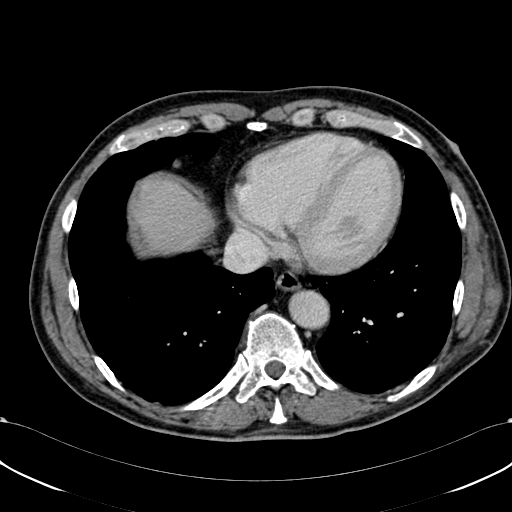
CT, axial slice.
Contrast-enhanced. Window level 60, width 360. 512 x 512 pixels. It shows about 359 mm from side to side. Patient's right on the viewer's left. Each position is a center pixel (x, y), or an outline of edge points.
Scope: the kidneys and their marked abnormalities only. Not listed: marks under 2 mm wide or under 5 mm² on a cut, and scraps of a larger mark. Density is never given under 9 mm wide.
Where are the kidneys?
The slice lies above the level of the kidneys, by roughly 8 cm; no kidney tissue is cut.
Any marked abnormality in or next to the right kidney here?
No.
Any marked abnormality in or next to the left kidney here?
No.